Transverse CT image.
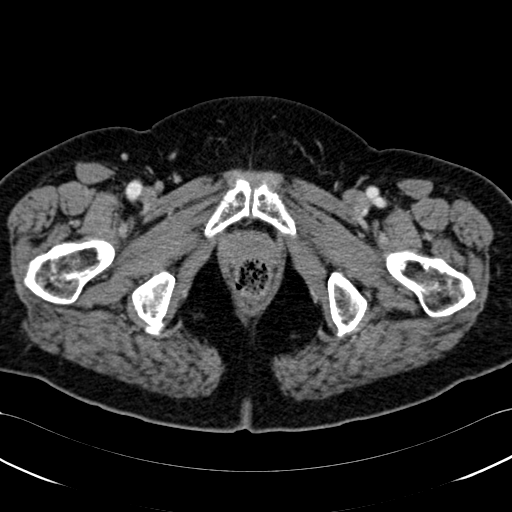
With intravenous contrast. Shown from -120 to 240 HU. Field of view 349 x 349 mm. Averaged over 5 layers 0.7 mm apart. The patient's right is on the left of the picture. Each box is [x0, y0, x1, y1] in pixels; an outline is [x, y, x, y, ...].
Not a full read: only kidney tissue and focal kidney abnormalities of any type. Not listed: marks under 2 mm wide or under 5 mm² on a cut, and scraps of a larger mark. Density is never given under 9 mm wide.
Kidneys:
The slice lies below the level of the kidneys, by roughly 19 cm; no kidney tissue is cut.